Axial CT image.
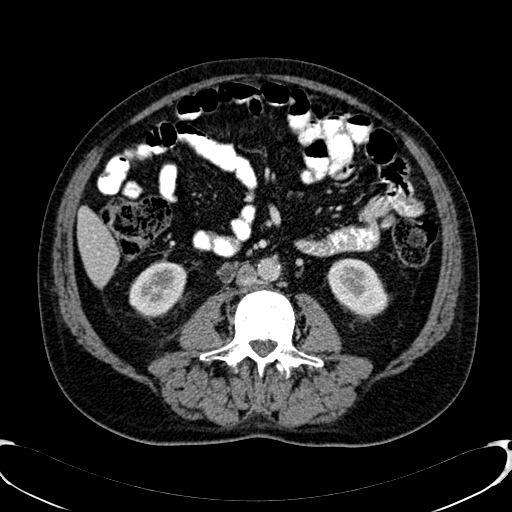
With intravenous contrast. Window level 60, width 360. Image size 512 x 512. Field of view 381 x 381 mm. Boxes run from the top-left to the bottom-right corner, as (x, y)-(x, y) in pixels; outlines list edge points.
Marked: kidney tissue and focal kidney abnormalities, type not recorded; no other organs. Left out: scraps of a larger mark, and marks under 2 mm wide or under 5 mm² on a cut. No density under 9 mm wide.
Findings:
Right kidney tissue: outline (160, 262) (171, 262) (183, 267) (185, 274) (187, 275) (187, 278) (185, 279) (183, 294) (181, 295) (180, 300) (167, 313) (156, 317) (146, 317) (138, 312) (130, 304) (130, 289) (132, 288) (134, 281) (137, 279) (138, 275) (142, 271), at the level of its lower pole. Left kidney tissue: outline (350, 258) (366, 262) (378, 274) (379, 279) (382, 282) (383, 287) (386, 290) (388, 296) (387, 306) (383, 312) (376, 314) (372, 317) (360, 316) (359, 314) (352, 312) (346, 306) (341, 304) (337, 300) (335, 294) (332, 292) (328, 278) (329, 270) (336, 262) (338, 262) (341, 259), at the level of its lower pole.
No focal abnormality is marked in either kidney on this image.